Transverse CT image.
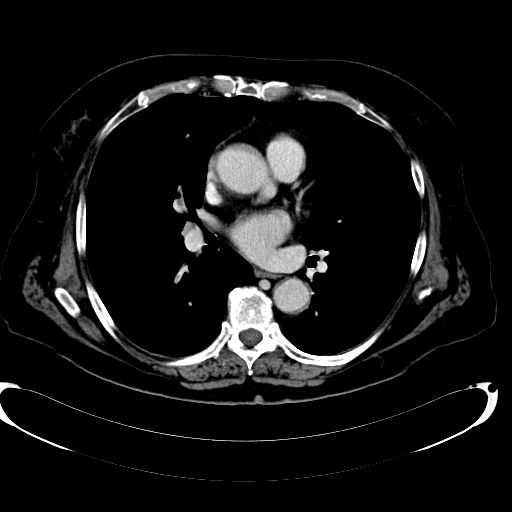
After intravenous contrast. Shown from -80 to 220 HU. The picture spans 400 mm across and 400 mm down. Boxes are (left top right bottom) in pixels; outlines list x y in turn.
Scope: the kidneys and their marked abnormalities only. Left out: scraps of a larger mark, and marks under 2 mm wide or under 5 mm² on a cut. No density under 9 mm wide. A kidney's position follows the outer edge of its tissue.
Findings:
The slice lies above the level of the kidneys, by roughly 14 cm; no kidney tissue is cut.